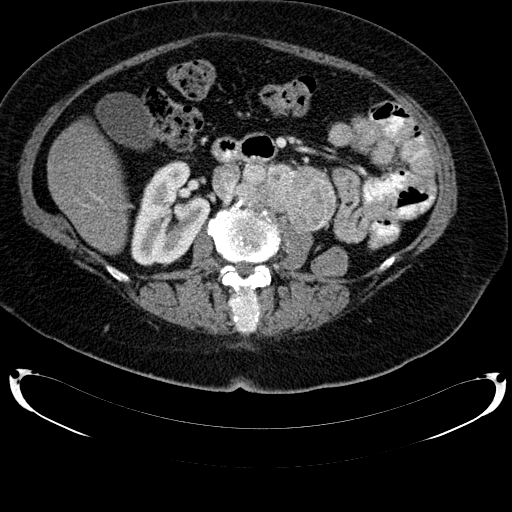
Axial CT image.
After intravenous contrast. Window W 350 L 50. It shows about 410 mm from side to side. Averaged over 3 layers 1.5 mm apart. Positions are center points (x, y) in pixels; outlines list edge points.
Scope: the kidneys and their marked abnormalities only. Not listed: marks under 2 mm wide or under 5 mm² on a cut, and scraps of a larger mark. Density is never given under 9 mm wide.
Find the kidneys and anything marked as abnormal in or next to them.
Right kidney tissue: outline (179, 162) (189, 165) (189, 174) (184, 183) (179, 185) (179, 193) (178, 189) (176, 186) (176, 187) (176, 199) (173, 190) (171, 195) (169, 208) (170, 216) (171, 213) (171, 228) (172, 229) (174, 227) (173, 209) (176, 205) (183, 206) (192, 204) (196, 200) (203, 200) (207, 202) (209, 213) (207, 215) (204, 226) (181, 255) (167, 263) (158, 261) (141, 263) (134, 258) (133, 246) (134, 236) (136, 232) (136, 222) (141, 213) (146, 192) (150, 182) (159, 172) (167, 166) (177, 164). There is no left kidney.